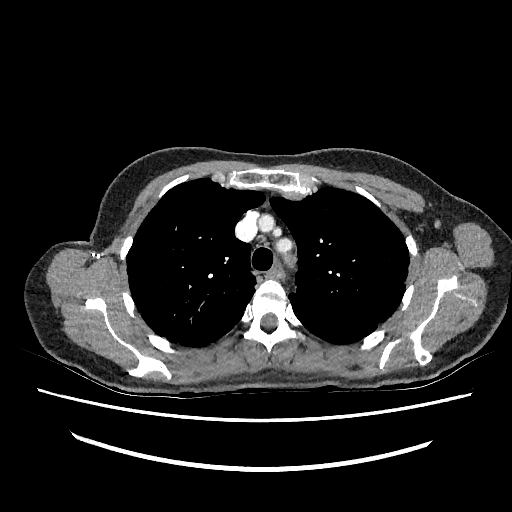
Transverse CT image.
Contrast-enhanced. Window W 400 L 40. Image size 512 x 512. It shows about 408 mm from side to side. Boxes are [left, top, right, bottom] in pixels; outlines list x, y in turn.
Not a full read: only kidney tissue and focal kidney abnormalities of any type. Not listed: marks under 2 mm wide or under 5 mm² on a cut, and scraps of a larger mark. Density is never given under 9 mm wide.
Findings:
No kidney is on this slice, which lies about 20 cm above the level of the kidneys.